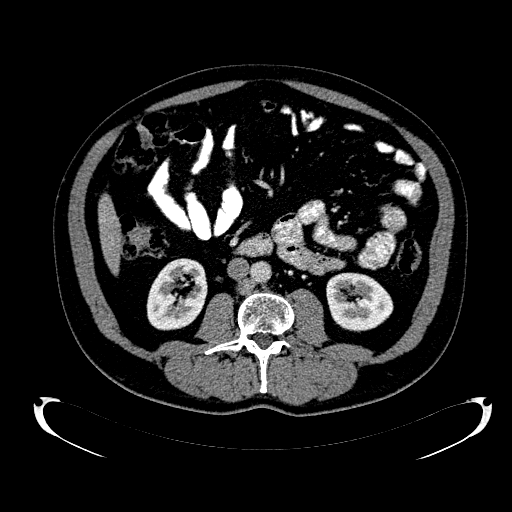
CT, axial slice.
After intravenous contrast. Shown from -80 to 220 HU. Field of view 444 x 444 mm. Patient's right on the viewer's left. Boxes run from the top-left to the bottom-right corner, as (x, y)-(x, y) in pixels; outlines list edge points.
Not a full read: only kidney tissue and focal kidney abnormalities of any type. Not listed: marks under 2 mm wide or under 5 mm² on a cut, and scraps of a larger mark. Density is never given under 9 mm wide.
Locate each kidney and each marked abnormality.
Right kidney tissue: outline (179, 258) (188, 258) (195, 260) (204, 268) (206, 274) (206, 282) (208, 285) (208, 293) (200, 314) (193, 322) (180, 329) (159, 330) (153, 327) (148, 319) (148, 296) (155, 279) (163, 267) (171, 261). Left kidney tissue: outline (342, 273) (363, 274) (378, 281) (389, 294) (392, 300) (393, 310) (389, 317) (377, 327) (368, 330) (347, 330) (339, 326) (332, 317) (330, 305) (326, 295) (326, 287) (331, 278); the slice crosses its lower pole.
No focal abnormality is marked in either kidney on this image.